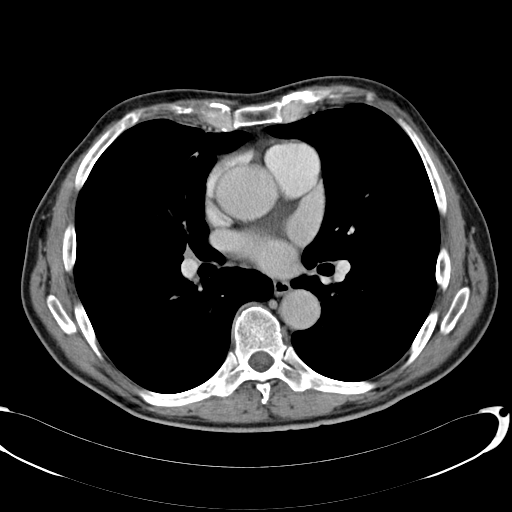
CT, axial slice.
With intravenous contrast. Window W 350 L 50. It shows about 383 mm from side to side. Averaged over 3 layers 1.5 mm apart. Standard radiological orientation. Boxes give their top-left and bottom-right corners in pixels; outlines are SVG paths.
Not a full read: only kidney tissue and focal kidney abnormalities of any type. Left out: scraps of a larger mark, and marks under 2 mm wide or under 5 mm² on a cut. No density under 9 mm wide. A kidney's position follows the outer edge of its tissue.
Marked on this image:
No kidney is on this slice, which lies about 14 cm above the level of the kidneys.